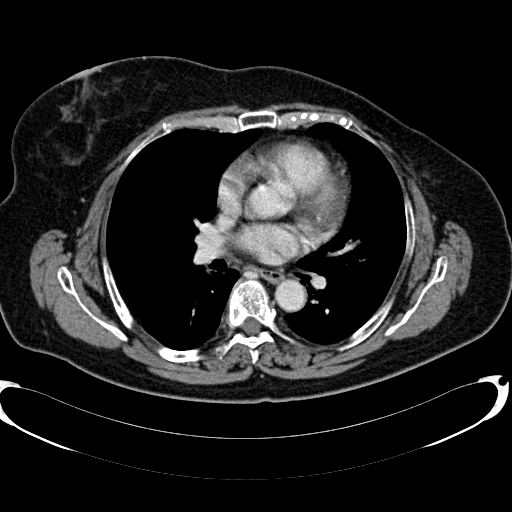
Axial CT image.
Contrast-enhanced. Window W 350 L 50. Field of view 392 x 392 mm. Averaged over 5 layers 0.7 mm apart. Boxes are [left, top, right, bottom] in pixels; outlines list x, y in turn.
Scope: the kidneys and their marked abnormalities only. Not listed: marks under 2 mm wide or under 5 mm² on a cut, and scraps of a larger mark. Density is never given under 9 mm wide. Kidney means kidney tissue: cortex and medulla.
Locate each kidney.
This slice is about 12 cm above the level of the kidneys and shows no kidney.
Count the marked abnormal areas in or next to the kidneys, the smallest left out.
None.